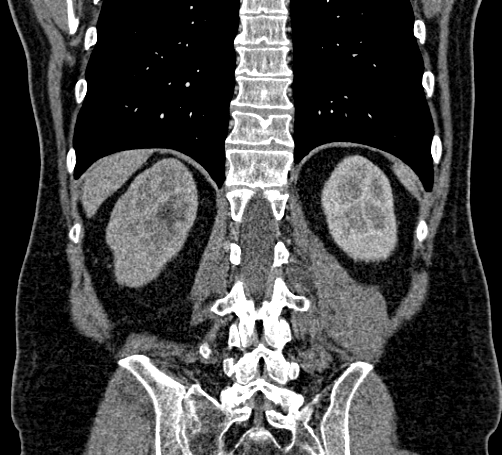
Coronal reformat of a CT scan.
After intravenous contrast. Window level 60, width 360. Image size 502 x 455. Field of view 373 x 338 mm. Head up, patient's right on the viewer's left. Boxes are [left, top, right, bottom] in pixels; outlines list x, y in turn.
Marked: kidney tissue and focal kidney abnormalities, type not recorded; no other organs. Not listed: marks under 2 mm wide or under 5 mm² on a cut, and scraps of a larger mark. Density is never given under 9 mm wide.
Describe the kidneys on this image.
Right kidney [105, 156, 199, 289]. The left renal parenchyma is at [321, 155, 399, 261].
No focal abnormality is marked in either kidney on this image.